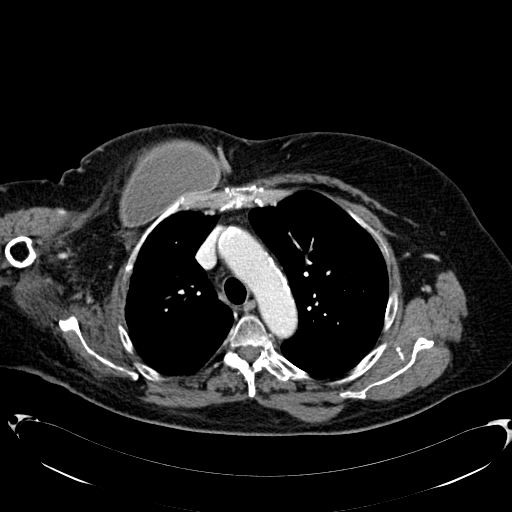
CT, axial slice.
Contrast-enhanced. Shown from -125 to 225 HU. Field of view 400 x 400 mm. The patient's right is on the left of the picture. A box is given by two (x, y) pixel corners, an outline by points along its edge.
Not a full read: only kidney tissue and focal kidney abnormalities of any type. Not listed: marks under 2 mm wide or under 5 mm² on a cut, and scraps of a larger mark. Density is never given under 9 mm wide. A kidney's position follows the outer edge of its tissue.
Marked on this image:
This slice is about 19 cm above the level of the kidneys and shows no kidney.